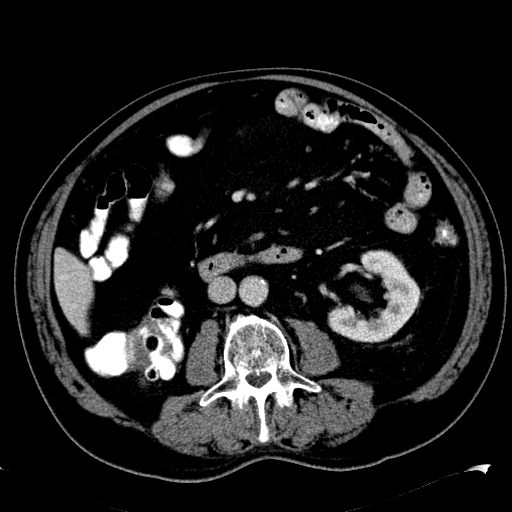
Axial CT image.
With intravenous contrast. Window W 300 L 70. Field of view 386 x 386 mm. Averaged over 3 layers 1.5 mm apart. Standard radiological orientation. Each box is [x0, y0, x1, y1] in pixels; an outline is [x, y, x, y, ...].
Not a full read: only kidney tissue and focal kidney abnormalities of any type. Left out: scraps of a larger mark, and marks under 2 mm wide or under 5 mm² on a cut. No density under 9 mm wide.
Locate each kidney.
The right kidney is absent. Left kidney tissue: [327, 249, 422, 344], at the level of its interpolar region.
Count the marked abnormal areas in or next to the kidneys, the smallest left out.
None to list on this cut.